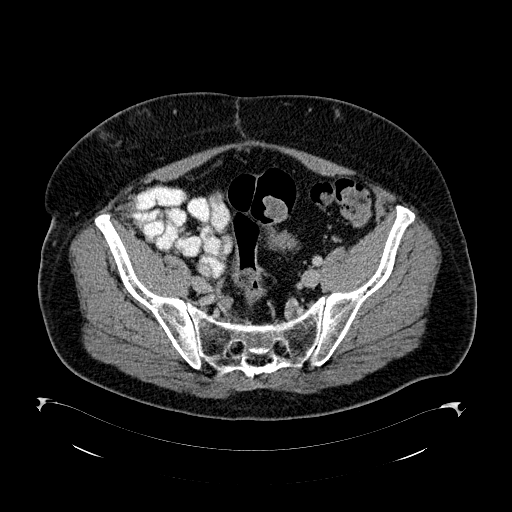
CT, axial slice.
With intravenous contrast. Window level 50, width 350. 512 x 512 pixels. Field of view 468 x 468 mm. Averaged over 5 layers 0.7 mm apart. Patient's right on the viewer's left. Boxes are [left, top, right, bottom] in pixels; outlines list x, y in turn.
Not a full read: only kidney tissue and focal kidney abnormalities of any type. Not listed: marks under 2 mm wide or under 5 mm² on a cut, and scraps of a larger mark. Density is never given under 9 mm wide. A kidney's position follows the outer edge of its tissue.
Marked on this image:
No kidney is on this slice, which lies about 14 cm below the level of the kidneys.